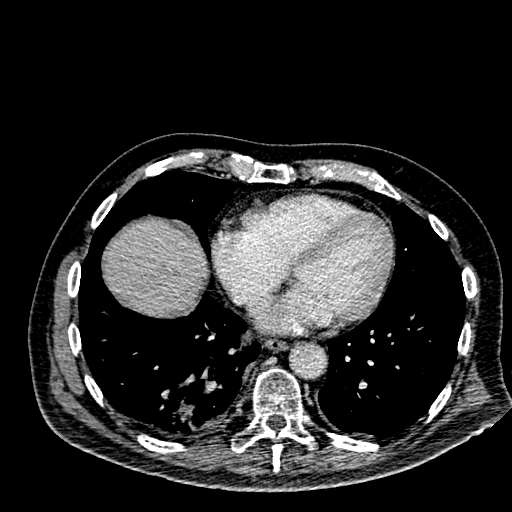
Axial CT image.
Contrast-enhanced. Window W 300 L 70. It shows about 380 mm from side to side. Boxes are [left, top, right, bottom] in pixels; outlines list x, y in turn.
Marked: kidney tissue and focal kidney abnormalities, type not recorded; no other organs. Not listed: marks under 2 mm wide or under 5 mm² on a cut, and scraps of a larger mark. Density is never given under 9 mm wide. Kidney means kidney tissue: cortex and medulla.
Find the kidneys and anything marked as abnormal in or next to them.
The slice lies above the level of the kidney, by about 9 cm; no kidney tissue is cut.